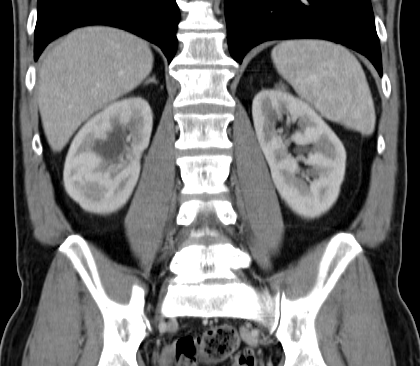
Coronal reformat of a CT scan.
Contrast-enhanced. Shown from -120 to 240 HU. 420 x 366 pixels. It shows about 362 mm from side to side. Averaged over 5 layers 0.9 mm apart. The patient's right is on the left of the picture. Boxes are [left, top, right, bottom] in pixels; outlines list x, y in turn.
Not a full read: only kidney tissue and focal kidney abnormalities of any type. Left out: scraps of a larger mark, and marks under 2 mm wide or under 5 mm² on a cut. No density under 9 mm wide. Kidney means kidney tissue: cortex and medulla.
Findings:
Right kidney tissue: outline [138, 97, 143, 98, 150, 105, 152, 110, 152, 129, 149, 144, 146, 147, 145, 152, 140, 157, 139, 173, 131, 195, 122, 208, 114, 213, 102, 215, 88, 212, 82, 208, 67, 193, 63, 182, 63, 171, 66, 156, 70, 149, 73, 139, 82, 126, 103, 108, 125, 98]. Left kidney tissue: outline [275, 86, 279, 90, 290, 92, 297, 98, 310, 105, 338, 136, 345, 147, 345, 178, 341, 185, 338, 198, 327, 212, 316, 218, 306, 218, 297, 214, 281, 197, 274, 183, 272, 172, 270, 170, 267, 159, 259, 143, 253, 121, 253, 98, 259, 91].
| Finding | Site and notes | Size | Density | Location |
|---|---|---|---|---|
| focal lesion, left kidney | upper third | 1.0 x 0.7 cm | - | [275, 81, 288, 93] |